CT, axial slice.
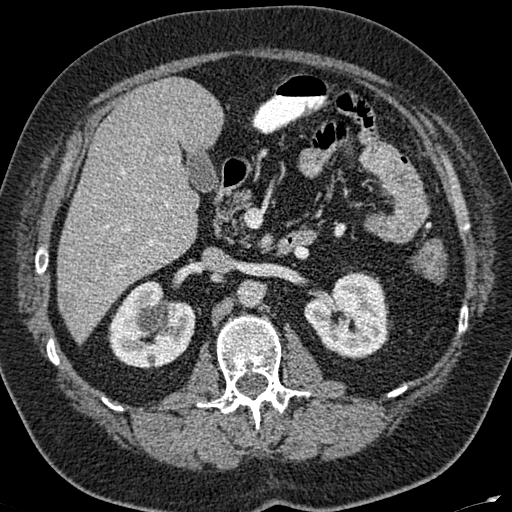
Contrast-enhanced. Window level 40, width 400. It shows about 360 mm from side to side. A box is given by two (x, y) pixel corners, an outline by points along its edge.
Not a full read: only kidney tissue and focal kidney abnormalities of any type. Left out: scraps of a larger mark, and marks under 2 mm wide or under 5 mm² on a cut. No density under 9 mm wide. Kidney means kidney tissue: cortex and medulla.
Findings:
Right kidney tissue: outline (150, 282) (158, 284) (161, 296) (159, 305) (145, 312) (140, 318) (140, 327) (146, 332) (143, 338) (143, 340) (148, 344) (157, 343) (159, 341) (159, 339) (170, 327) (172, 307) (177, 302) (182, 302) (191, 307) (195, 314) (195, 329) (193, 331) (191, 340) (185, 350) (178, 357) (169, 363) (162, 366) (156, 366) (156, 356) (153, 353) (149, 353) (146, 358) (149, 367) (131, 366) (120, 360) (114, 353) (111, 346) (111, 325) (116, 312) (125, 300) (125, 298) (140, 285). Left kidney tissue: (304, 271)-(389, 359).
1.0 x 0.8 cm lesion of the right kidney, posterior part, at (145, 352)-(158, 368).
No lesion is recorded in the left kidney on this cut.